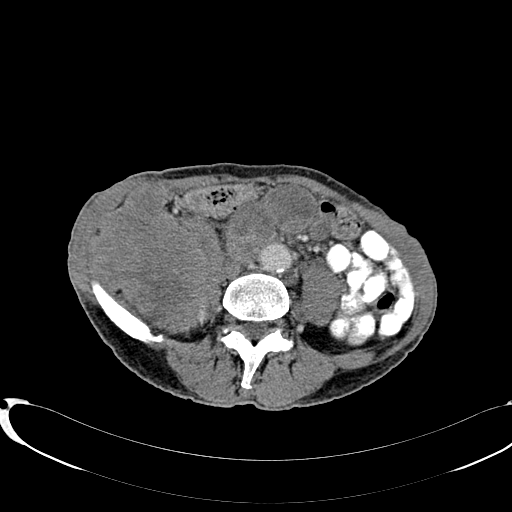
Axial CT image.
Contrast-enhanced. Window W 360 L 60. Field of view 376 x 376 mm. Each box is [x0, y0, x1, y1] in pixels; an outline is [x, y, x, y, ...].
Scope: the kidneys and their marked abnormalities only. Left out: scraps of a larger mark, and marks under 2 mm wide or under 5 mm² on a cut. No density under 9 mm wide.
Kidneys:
No kidney is on this slice, which lies about 3 cm below the level of the kidneys.